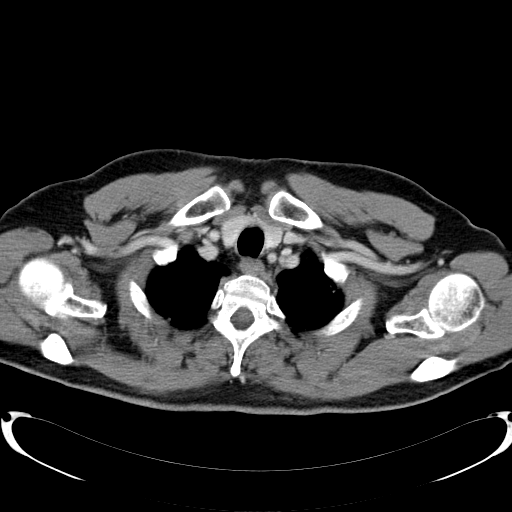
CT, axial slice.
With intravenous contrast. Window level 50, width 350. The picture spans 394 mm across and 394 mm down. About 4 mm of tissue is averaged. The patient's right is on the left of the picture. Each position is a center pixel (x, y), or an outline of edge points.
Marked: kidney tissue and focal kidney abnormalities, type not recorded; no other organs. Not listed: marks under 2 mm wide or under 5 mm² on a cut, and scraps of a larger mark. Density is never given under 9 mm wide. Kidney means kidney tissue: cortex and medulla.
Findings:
This slice is about 24 cm above the level of the kidneys and shows no kidney.